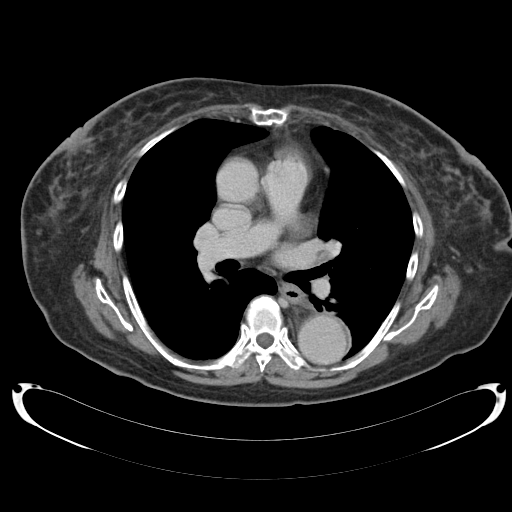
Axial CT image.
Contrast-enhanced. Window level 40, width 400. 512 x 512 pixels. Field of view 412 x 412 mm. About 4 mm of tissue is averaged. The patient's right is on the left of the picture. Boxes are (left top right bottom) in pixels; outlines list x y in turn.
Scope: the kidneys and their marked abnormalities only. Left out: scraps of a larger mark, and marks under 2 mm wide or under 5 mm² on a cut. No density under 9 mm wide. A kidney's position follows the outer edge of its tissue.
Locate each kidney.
This slice is about 14 cm above the level of the kidneys and shows no kidney.
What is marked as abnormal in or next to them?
None.